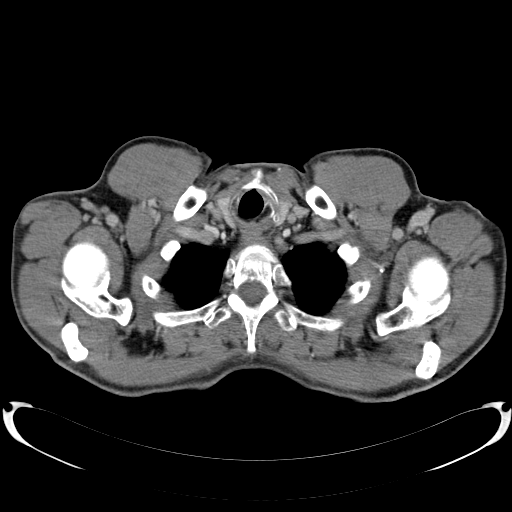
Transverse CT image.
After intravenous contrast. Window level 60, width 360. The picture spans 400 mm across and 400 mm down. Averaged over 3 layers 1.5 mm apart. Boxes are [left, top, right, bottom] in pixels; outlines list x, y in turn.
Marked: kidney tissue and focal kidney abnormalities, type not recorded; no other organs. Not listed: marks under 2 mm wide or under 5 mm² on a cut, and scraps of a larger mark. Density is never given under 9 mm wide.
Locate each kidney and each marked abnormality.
No kidney is on this slice, which lies roughly 21 cm above the level of the kidneys.